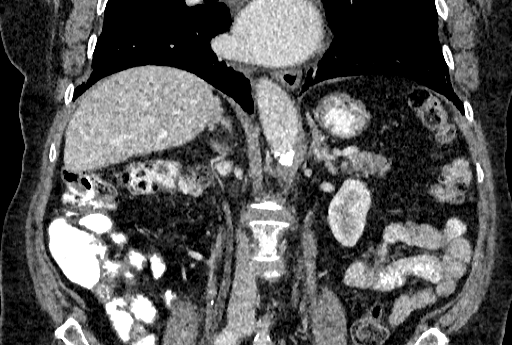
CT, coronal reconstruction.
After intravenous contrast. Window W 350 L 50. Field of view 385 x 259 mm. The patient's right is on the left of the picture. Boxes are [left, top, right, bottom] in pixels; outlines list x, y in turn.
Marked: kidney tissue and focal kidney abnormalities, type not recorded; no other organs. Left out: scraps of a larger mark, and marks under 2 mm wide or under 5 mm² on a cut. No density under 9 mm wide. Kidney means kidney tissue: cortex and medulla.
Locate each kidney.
The right kidney is not seen on this cut. Left kidney tissue: outline [350, 179, 360, 180, 366, 185, 371, 195, 371, 206, 367, 209, 366, 223, 359, 241, 355, 245, 349, 246, 340, 243, 334, 237, 332, 230, 327, 222, 327, 217, 331, 201, 340, 190, 343, 184].
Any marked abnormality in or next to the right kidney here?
No.
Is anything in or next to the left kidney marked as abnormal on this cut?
No. No focal lesion is recorded in the left kidney on this cut.